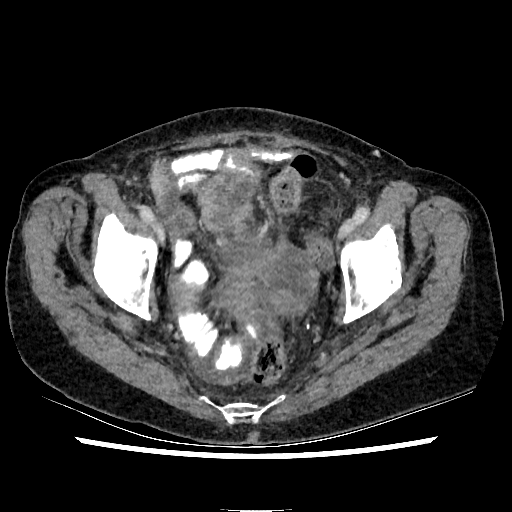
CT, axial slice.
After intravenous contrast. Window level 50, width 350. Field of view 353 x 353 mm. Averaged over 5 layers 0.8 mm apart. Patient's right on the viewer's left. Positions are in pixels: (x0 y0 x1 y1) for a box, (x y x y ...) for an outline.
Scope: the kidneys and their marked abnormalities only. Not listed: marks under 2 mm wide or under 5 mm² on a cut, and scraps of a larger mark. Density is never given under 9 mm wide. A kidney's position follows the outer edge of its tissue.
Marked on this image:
The slice lies below the level of the kidneys, by about 13 cm; no kidney tissue is cut.